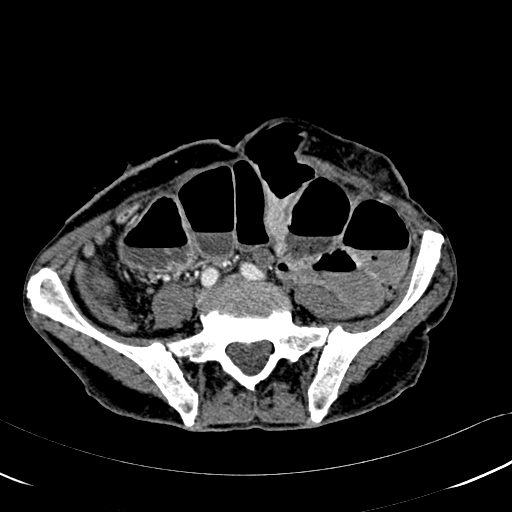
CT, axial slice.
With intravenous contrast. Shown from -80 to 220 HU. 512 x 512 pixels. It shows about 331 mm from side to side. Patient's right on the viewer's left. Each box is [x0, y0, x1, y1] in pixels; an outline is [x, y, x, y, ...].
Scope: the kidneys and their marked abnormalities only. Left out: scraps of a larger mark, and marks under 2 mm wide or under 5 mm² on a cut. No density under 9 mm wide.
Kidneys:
No kidney is on this slice, which lies about 9 cm below the level of the kidneys.